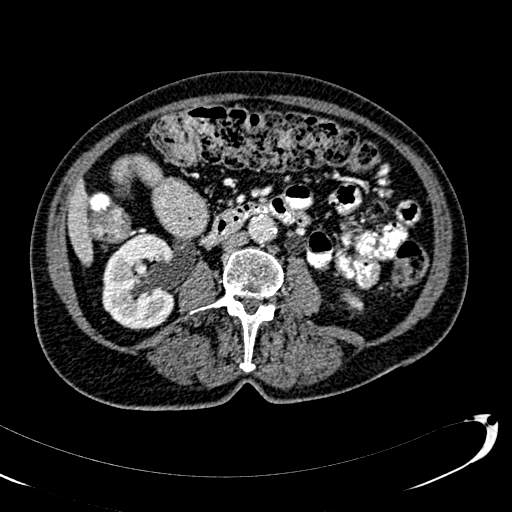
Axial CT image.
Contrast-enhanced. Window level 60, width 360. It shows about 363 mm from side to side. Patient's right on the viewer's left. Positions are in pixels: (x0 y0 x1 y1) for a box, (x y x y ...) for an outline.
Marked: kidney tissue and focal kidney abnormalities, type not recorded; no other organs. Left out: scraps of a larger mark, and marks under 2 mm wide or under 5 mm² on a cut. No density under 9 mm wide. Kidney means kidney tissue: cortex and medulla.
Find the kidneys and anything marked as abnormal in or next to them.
Right kidney (101 232 175 331), cut through its mid portion. The left renal parenchyma is at (341 286 366 314); the slice crosses its lower pole.
No focal abnormality is marked in either kidney on this image.